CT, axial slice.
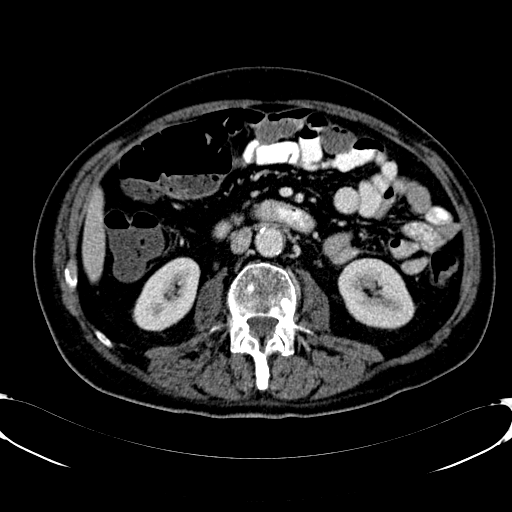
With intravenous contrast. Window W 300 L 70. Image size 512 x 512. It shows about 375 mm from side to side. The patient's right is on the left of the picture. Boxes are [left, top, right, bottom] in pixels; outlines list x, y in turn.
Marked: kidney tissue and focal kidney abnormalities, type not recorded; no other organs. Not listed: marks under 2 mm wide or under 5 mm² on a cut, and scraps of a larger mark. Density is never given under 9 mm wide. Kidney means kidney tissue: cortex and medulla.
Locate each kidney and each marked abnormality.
Right kidney tissue: [132, 256, 202, 332]. Left kidney [336, 256, 417, 331].
No focal abnormality is marked in either kidney on this image.